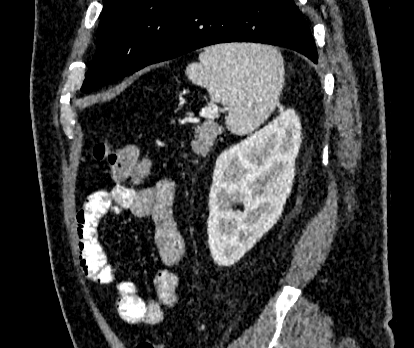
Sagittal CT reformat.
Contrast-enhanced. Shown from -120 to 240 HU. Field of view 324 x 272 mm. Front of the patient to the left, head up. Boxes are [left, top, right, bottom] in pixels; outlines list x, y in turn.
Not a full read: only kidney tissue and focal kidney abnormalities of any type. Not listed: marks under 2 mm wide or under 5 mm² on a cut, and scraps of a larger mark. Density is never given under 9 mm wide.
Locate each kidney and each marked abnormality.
Left kidney [207, 110, 302, 267].
No focal abnormality is marked in the left kidney on this image.